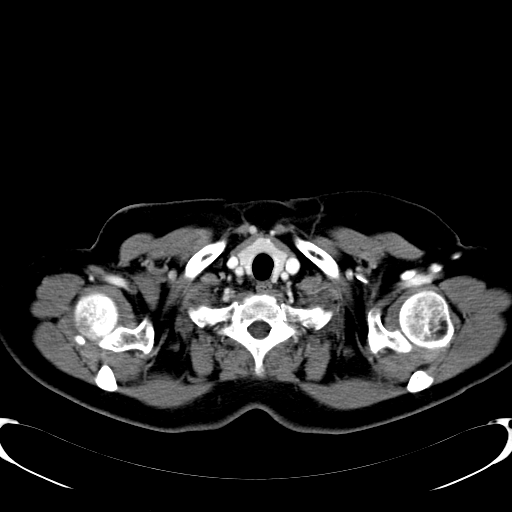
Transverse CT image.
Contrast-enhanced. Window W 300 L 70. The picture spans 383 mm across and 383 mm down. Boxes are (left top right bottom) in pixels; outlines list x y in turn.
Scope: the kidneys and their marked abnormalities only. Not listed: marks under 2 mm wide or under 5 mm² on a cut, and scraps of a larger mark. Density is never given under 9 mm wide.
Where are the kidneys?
The slice lies above the level of the kidneys, by roughly 26 cm; no kidney tissue is cut.
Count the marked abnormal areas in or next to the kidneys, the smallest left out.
None.